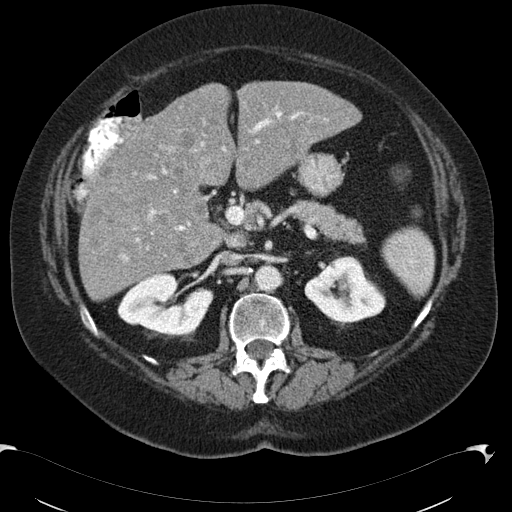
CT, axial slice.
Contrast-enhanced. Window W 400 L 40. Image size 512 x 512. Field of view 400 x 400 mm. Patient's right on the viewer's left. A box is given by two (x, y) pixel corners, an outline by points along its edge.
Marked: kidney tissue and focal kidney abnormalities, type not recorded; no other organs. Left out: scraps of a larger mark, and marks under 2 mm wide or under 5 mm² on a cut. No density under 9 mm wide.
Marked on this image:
The right renal parenchyma is at (116, 273)-(214, 337); the slice crosses its middle third. Left kidney (303, 257)-(386, 325).
Left renal lesion, at (329, 262)-(336, 269); smaller than 5 mm in this plane.
No lesion is recorded in the right kidney on this cut.